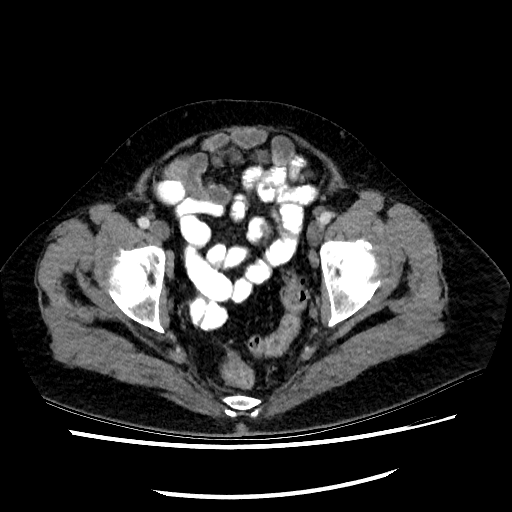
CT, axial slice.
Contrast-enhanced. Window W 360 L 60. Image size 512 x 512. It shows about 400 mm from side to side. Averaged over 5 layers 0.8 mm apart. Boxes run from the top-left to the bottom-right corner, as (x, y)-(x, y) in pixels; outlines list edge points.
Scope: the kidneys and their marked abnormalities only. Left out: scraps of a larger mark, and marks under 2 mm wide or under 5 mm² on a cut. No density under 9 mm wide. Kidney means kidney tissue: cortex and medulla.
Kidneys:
The slice lies below the level of the kidneys, by roughly 12 cm; no kidney tissue is cut.